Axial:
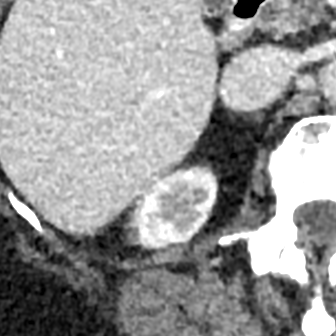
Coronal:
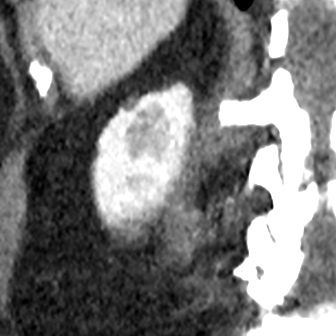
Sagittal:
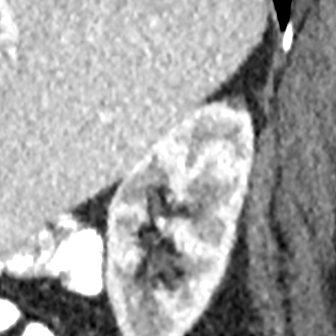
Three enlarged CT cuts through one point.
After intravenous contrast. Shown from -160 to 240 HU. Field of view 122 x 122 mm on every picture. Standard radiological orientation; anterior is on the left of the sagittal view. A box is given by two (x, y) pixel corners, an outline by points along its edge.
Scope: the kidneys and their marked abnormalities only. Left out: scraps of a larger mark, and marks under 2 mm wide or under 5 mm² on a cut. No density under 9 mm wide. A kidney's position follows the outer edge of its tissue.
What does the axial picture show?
Right kidney tissue: (128, 165)-(219, 252), cut through its upper pole.
- 8 x 6 mm lesion of the right kidney, posterolateral part, at (122, 224)-(142, 247).
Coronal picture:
Right kidney tissue: (87, 82)-(195, 228).
Lesion of the right kidney, lateral upper pole, 8 x 6 mm, at (119, 92)-(143, 115).
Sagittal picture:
Right kidney tissue: (102, 99)-(256, 335).
- The right kidney has a lesion of 8 x 6 mm, upper pole, at (223, 92)-(248, 114).
The lesion at (122, 224)-(142, 247) (axial), (119, 92)-(143, 115) (coronal) and (223, 92)-(248, 114) (sagittal) is one and the same: right kidney, posterolateral upper pole, transverse 7 mm, AP 8 mm, craniocaudal 7 mm.